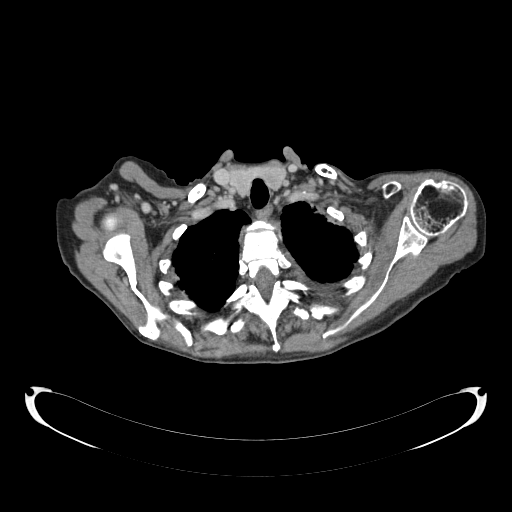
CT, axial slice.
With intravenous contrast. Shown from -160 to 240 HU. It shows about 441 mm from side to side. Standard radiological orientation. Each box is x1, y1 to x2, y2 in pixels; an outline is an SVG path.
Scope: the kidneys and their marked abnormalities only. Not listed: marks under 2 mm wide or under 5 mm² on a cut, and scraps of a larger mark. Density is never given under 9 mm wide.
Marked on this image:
The slice lies above the level of the kidneys, by about 20 cm; no kidney tissue is cut.